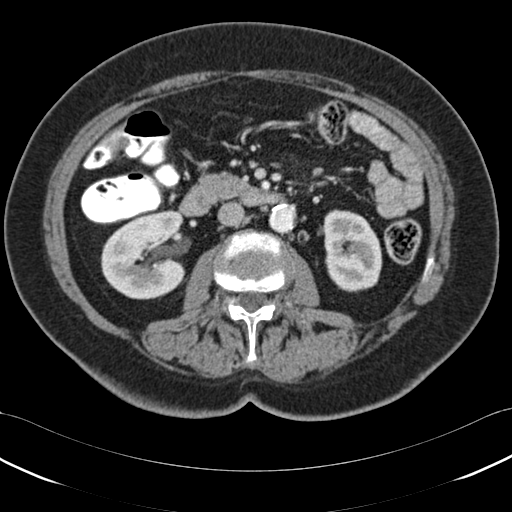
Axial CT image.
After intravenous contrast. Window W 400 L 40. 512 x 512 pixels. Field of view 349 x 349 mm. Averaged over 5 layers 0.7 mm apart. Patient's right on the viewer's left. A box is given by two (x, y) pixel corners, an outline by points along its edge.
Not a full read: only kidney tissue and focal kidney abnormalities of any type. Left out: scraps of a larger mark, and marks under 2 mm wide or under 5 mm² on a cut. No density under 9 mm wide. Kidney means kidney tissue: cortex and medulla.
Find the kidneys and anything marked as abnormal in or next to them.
The right renal parenchyma is at (99, 209)-(185, 301); the slice crosses its interpolar region. Left kidney tissue: (322, 208)-(384, 294).
| Finding and side | Description | Size on this cut | Attenuation | Position |
|---|---|---|---|---|
| focal lesion, left kidney | posterolateral part | 7 x 5 mm | - | (362, 260)-(374, 269) |